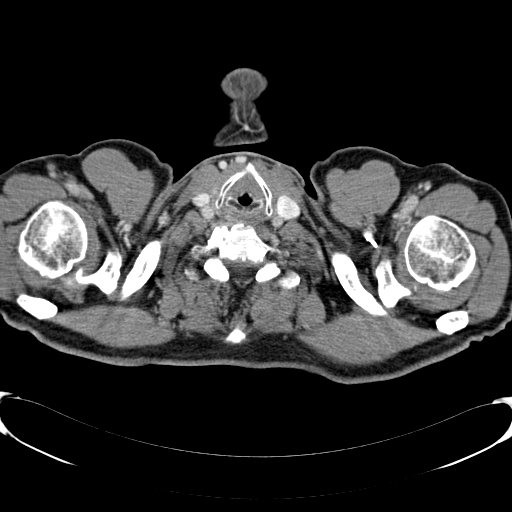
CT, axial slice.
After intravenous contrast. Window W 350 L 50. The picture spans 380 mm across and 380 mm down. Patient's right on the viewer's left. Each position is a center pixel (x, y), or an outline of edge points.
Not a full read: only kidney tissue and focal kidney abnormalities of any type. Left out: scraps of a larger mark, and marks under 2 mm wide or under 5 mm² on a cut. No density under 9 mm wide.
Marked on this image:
This slice is about 30 cm above the level of the kidneys and shows no kidney.